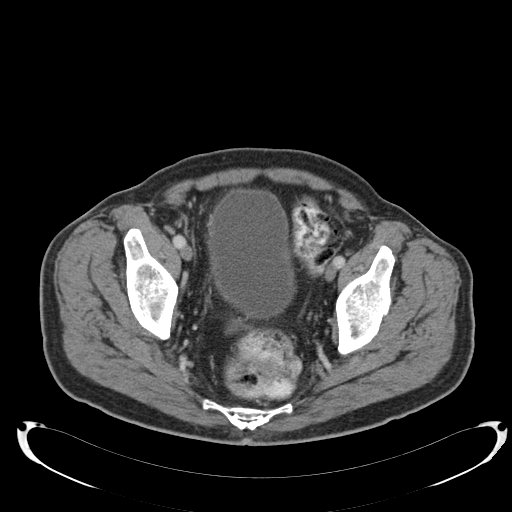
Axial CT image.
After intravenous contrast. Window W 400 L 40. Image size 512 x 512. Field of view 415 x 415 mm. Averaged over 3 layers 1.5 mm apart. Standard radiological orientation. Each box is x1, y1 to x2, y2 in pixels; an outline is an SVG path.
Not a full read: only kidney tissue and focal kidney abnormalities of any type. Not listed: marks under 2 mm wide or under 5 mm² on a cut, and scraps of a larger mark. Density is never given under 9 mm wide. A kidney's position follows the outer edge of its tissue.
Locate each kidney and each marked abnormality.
The slice lies below the level of the kidneys, by about 12 cm; no kidney tissue is cut.